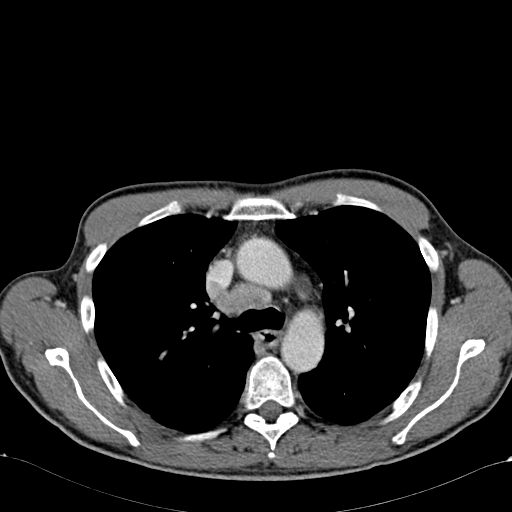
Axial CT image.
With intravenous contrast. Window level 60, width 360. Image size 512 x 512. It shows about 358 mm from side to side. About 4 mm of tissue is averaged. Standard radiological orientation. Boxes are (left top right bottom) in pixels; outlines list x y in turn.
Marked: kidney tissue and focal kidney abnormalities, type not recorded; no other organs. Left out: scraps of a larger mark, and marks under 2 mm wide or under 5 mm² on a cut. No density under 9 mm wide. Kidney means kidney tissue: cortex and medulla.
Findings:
This slice is roughly 19 cm above the level of the kidney and shows no kidney.